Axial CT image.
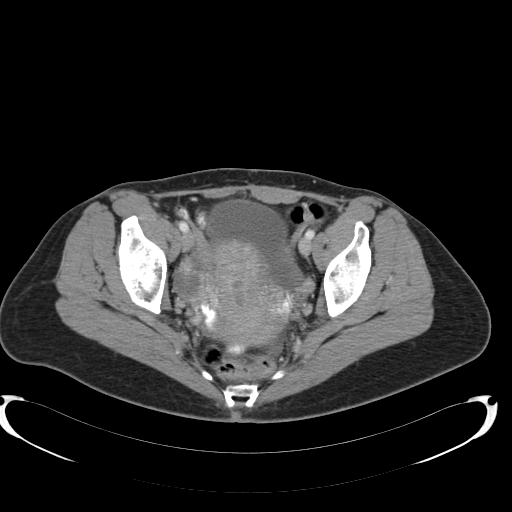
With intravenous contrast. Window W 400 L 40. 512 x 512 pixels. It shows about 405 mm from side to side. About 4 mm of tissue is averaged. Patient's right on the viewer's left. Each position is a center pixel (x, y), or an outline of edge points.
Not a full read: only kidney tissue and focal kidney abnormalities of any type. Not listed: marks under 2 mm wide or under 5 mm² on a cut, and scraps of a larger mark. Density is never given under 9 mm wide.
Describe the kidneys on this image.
No kidney is on this slice, which lies roughly 14 cm below the level of the kidney.